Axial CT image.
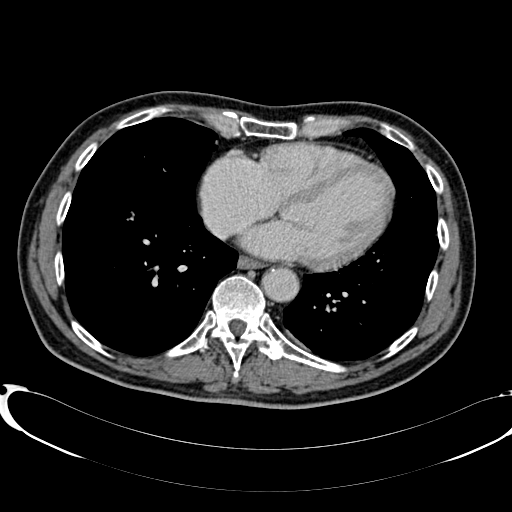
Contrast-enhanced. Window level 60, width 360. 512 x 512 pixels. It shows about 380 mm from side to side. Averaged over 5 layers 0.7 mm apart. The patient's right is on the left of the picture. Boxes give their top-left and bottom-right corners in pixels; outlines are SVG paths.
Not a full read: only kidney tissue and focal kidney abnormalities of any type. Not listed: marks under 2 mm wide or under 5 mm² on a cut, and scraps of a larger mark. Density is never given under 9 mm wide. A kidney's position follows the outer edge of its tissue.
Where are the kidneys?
This slice is about 13 cm above the level of the kidney and shows no kidney.
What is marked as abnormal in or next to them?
None.